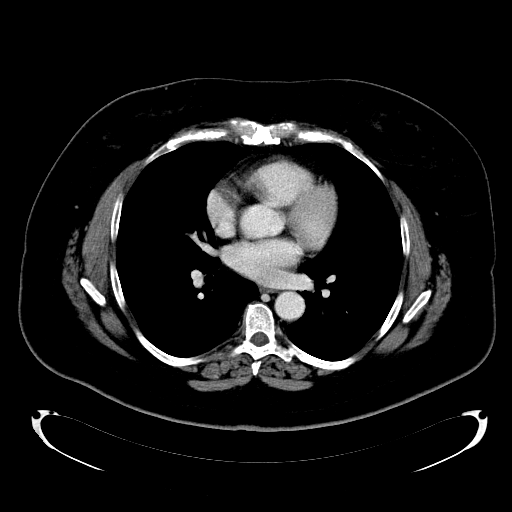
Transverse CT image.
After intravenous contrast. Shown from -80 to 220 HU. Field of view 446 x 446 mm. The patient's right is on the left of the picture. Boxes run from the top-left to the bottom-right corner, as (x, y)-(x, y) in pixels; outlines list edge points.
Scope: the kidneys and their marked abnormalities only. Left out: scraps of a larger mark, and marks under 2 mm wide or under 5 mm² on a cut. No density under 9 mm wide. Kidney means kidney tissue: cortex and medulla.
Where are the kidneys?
This slice is about 13 cm above the level of the kidneys and shows no kidney.
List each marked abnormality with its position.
None.